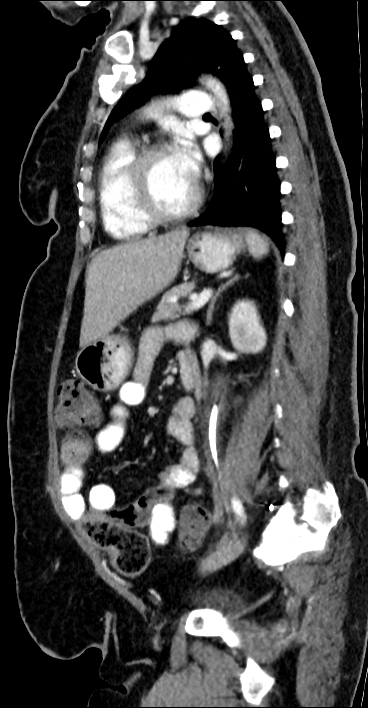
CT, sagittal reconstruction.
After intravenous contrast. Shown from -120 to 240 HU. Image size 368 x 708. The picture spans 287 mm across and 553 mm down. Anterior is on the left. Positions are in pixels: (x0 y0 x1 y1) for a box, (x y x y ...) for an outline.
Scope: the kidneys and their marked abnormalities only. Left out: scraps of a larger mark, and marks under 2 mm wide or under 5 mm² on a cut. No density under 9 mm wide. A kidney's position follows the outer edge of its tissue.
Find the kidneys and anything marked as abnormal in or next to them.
Left kidney (227 299 268 355).
No focal abnormality is marked in the left kidney on this image.